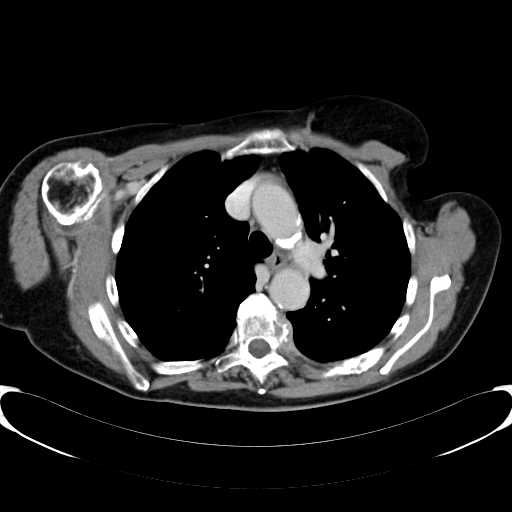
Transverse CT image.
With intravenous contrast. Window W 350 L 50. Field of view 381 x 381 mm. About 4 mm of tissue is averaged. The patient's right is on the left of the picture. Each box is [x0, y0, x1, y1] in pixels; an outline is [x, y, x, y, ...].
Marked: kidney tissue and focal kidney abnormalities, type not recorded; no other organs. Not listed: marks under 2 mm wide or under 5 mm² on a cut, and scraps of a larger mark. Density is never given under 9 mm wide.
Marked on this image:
The slice lies above the level of the kidneys, by about 13 cm; no kidney tissue is cut.